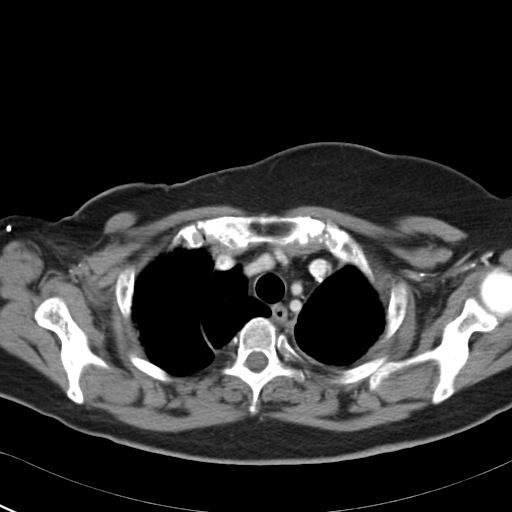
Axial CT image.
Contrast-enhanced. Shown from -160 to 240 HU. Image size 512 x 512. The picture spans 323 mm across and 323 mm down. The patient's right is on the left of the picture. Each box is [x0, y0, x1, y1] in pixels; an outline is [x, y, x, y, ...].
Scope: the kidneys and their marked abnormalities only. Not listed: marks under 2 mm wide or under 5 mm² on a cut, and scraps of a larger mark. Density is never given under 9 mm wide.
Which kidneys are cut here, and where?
No kidney is on this slice, which lies about 23 cm above the level of the kidneys.
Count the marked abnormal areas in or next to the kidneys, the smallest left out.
None.